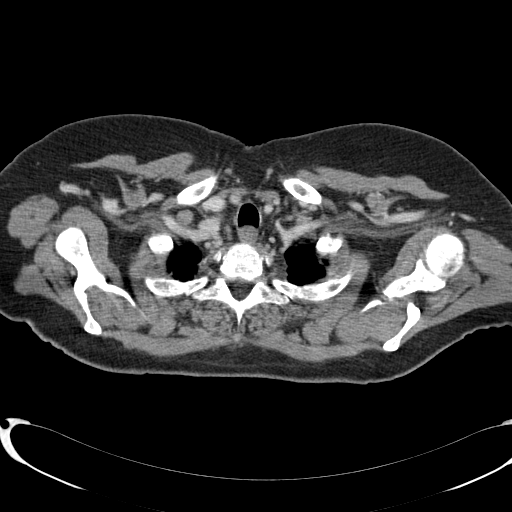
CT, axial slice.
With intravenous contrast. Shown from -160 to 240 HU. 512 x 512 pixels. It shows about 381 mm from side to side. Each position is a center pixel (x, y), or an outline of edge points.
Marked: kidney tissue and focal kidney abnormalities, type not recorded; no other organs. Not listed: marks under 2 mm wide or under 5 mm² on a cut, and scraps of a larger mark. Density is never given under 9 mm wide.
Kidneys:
The slice lies above the level of the kidneys, by roughly 24 cm; no kidney tissue is cut.